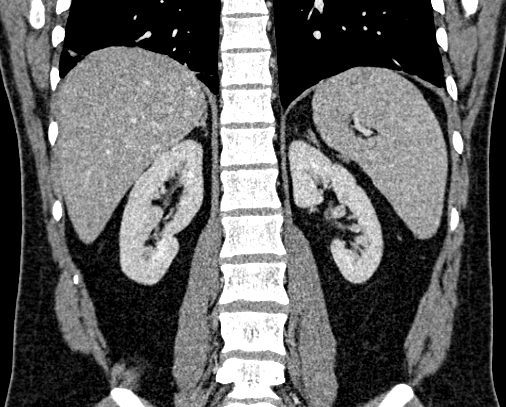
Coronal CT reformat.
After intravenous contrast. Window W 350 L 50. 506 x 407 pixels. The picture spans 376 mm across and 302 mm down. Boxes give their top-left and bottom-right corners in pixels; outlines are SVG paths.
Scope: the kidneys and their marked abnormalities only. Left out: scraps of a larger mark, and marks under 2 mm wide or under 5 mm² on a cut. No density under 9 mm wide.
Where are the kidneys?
The right renal parenchyma is at x1=117 y1=138 x2=205 y2=287. The left renal parenchyma is at x1=287 y1=140 x2=385 y2=287.
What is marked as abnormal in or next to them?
No focal abnormality is recorded in either kidney on this cut.